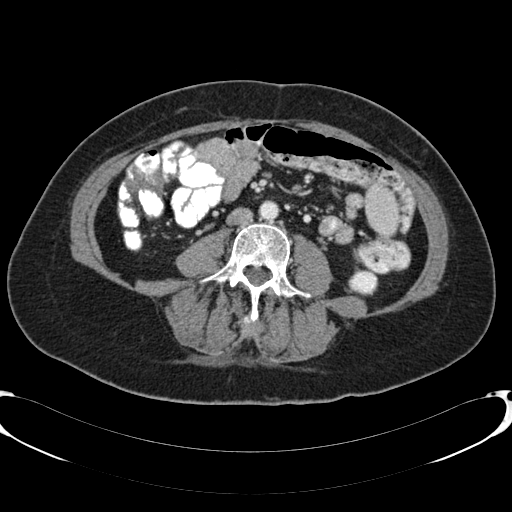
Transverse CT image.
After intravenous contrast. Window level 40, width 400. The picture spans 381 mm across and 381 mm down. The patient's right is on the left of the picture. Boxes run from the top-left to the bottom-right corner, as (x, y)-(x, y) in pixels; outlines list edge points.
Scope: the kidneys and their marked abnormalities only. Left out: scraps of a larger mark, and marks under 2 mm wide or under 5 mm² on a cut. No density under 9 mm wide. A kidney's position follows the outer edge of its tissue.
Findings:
The right kidney is not seen on this cut. Left kidney tissue: (346, 269)-(380, 296); the slice crosses its lower third.
No focal abnormality is marked in the left kidney on this image.